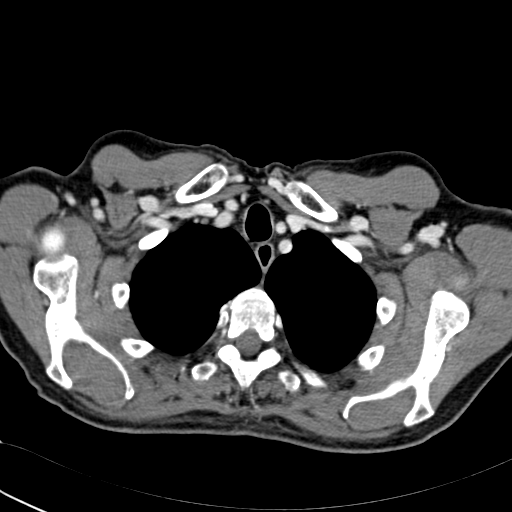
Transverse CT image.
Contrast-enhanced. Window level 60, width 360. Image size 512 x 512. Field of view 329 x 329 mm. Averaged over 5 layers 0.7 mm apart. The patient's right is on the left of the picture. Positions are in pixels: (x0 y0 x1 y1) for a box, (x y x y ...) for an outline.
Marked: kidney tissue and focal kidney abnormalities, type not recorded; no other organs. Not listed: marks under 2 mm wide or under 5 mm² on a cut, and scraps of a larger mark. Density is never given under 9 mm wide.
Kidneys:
This slice is roughly 25 cm above the level of the kidney and shows no kidney.